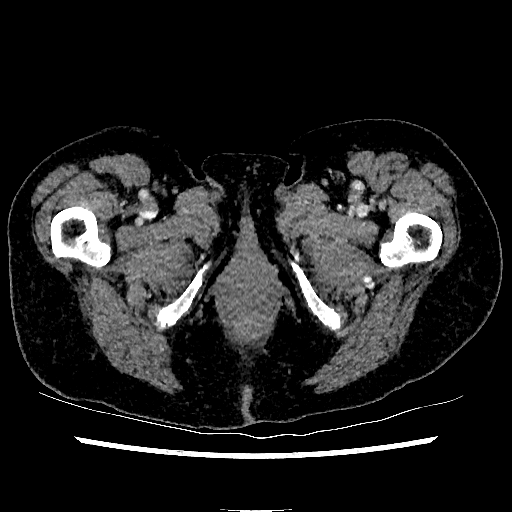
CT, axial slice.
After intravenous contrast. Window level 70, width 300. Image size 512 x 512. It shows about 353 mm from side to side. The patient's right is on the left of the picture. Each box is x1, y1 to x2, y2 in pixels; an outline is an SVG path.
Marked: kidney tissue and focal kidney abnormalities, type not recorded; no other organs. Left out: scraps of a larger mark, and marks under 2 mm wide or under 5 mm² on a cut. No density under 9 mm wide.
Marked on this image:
No kidney is on this slice, which lies roughly 21 cm below the level of the kidneys.